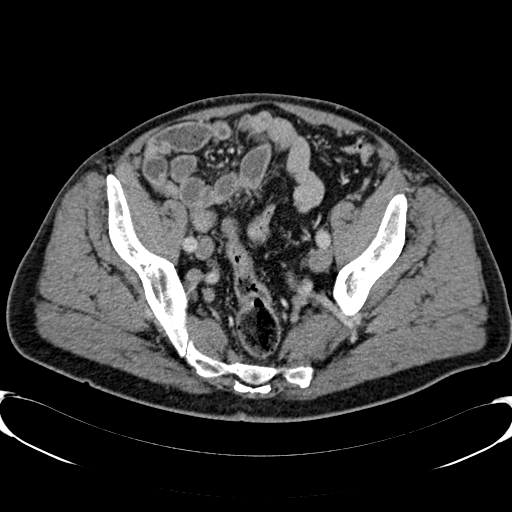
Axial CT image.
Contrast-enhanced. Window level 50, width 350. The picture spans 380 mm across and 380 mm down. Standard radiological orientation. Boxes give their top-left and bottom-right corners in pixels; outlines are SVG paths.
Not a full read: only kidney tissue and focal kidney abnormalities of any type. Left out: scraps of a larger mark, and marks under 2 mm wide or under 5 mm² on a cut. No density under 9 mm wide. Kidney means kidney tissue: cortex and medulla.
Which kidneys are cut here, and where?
The slice lies below the level of the kidneys, by about 10 cm; no kidney tissue is cut.
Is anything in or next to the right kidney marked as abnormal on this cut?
No.
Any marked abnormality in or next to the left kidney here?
No.